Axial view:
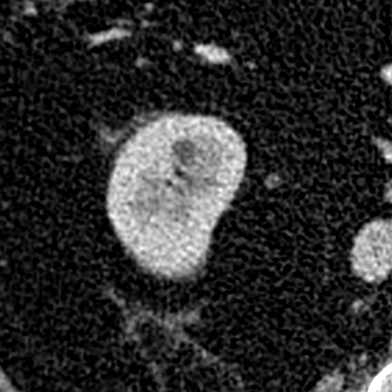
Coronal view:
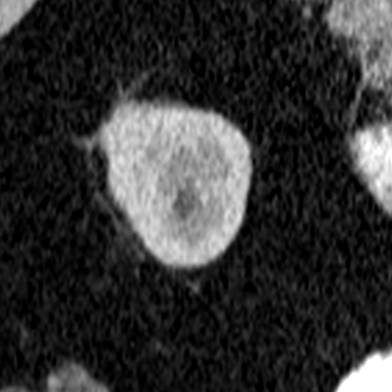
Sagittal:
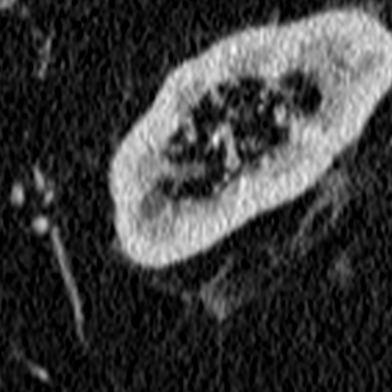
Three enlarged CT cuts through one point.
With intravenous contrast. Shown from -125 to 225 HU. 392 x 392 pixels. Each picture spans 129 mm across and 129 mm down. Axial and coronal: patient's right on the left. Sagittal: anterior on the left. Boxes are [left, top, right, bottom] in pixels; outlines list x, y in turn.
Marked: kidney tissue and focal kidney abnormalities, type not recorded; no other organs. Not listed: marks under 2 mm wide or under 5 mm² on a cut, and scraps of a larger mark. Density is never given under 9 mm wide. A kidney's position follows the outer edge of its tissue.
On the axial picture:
Right kidney tissue: [105, 113, 248, 281].
Abnormality of the right kidney, anterior part, 9 by 8 mm, at [170, 137, 199, 166].
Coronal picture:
Right kidney tissue: [100, 100, 256, 273].
Abnormality of the right kidney, 11 by 9 mm, at [170, 189, 203, 224].
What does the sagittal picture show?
The right renal parenchyma is at [107, 0, 391, 273].
- Abnormality of the right kidney, anterior part, 11 by 8 mm, at [137, 189, 168, 224].
Axial [170, 137, 199, 166], coronal [170, 189, 203, 224] and sagittal [137, 189, 168, 224] show the same abnormality: right kidney, transverse 10 mm, AP 9 mm, craniocaudal 10 mm.